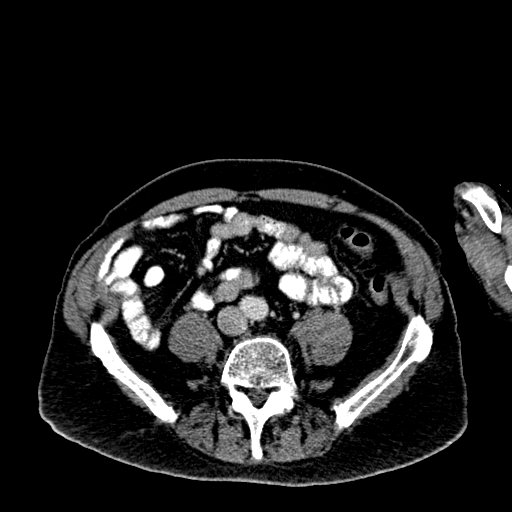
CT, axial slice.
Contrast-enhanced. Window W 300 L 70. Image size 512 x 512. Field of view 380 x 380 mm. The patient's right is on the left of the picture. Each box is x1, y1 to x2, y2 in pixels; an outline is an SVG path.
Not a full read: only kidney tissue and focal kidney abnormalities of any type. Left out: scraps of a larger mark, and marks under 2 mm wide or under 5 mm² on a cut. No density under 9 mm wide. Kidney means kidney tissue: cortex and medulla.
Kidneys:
No kidney is on this slice, which lies less than 3 cm below the level of the kidney.